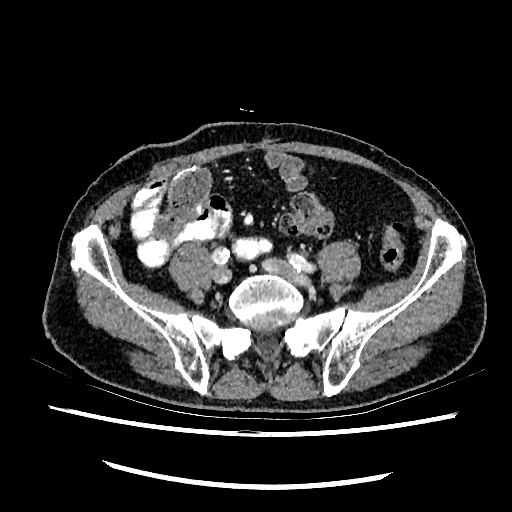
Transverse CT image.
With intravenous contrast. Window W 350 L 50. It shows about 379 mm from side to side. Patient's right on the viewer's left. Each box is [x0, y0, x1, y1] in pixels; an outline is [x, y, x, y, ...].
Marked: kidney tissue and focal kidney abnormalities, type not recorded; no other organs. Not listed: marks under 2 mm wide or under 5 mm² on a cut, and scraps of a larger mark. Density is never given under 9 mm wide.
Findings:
The slice lies below the level of the kidneys, by roughly 7 cm; no kidney tissue is cut.